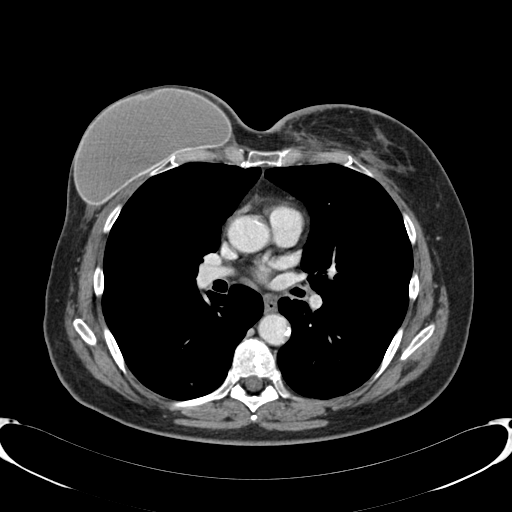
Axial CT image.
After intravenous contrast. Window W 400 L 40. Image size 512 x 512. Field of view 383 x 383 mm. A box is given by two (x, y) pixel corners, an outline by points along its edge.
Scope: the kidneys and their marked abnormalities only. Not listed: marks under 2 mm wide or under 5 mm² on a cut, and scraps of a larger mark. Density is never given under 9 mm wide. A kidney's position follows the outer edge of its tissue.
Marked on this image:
No kidney is on this slice, which lies about 14 cm above the level of the kidneys.